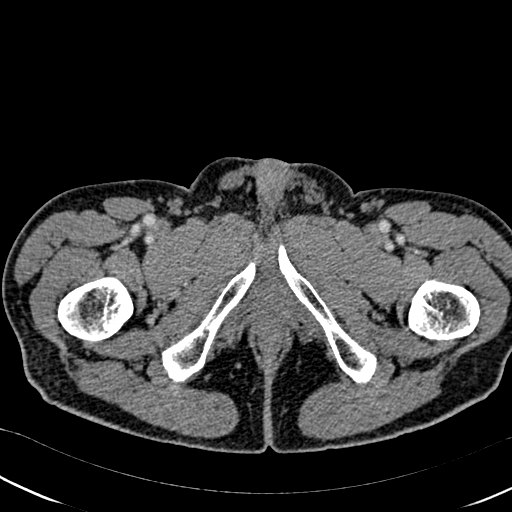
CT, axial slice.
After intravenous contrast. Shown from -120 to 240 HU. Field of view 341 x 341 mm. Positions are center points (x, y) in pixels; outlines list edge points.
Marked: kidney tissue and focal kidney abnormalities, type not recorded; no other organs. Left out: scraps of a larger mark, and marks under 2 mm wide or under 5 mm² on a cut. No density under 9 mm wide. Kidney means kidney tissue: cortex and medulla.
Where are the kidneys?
This slice is about 24 cm below the level of the kidneys and shows no kidney.
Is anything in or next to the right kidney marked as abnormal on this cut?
No.
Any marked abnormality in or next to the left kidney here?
No.